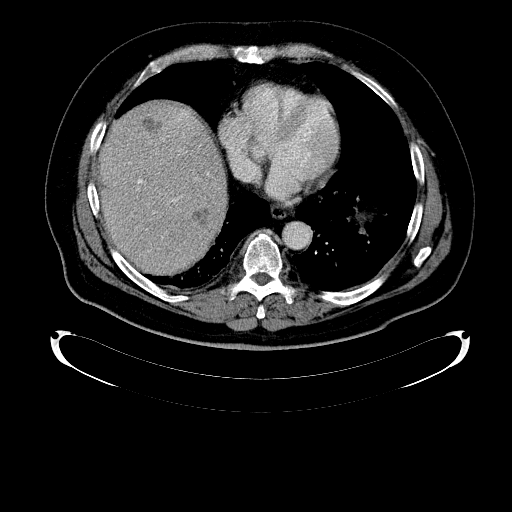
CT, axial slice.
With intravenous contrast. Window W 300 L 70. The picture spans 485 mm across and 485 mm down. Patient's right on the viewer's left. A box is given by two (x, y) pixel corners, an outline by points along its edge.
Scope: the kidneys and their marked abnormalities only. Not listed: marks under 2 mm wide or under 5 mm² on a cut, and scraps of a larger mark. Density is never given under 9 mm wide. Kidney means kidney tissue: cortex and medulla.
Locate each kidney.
The slice lies above the level of the kidneys, by roughly 9 cm; no kidney tissue is cut.
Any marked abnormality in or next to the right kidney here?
No.
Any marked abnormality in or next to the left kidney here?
No.